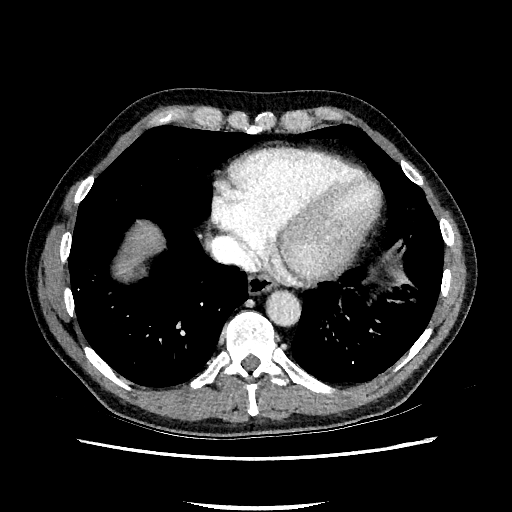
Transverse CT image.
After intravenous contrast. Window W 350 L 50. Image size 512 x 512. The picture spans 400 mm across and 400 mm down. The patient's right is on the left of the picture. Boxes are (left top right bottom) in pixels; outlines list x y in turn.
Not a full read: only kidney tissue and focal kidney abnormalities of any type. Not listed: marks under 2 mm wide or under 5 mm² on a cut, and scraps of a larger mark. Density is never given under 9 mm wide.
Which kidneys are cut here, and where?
The slice lies above the level of the kidneys, by roughly 7 cm; no kidney tissue is cut.
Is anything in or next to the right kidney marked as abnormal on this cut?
No.
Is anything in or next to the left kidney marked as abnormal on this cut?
No.